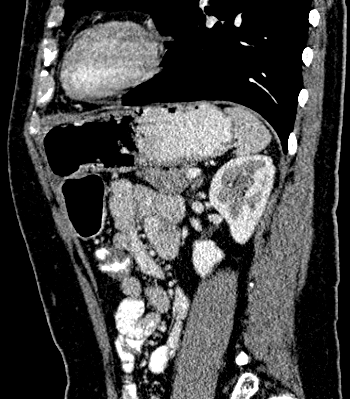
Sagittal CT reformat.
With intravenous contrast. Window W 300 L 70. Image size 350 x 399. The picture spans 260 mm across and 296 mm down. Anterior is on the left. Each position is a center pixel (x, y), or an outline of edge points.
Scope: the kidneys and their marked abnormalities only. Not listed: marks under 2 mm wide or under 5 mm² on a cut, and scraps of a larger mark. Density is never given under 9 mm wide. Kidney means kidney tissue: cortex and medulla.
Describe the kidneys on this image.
Left kidney tissue: in two parts, outline (204, 240) (211, 241) (215, 244) (215, 246) (217, 248) (222, 250) (223, 251) (223, 257) (219, 259) (215, 263) (215, 265) (206, 274) (200, 274) (196, 272) (195, 270) (195, 261) (193, 255) (194, 254) (195, 244) (197, 242) (201, 242) and outline (255, 155) (263, 155) (269, 157) (275, 168) (273, 171) (274, 179) (272, 182) (272, 187) (268, 191) (268, 199) (266, 204) (261, 212) (260, 217) (255, 223) (255, 230) (243, 243) (233, 236) (232, 231) (227, 222) (212, 204) (209, 198) (209, 190) (217, 172) (224, 165) (230, 161) (243, 156).
No abnormality is recorded in the left kidney on this cut.